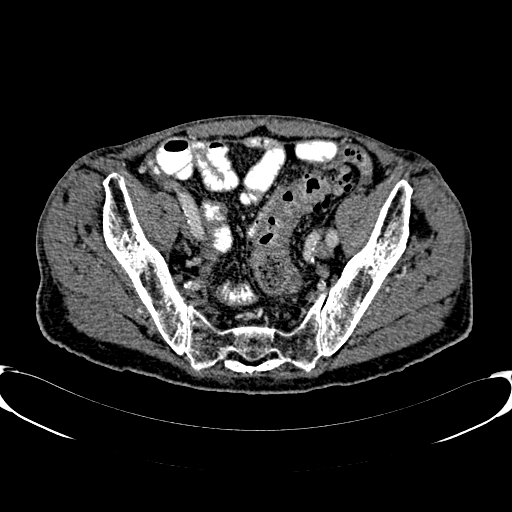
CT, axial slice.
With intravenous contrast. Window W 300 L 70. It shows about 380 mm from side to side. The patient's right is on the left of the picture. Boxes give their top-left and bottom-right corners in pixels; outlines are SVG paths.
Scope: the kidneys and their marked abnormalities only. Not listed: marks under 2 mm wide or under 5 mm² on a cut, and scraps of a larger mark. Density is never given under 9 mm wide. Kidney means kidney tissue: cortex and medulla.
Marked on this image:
The slice lies below the level of the kidneys, by about 14 cm; no kidney tissue is cut.